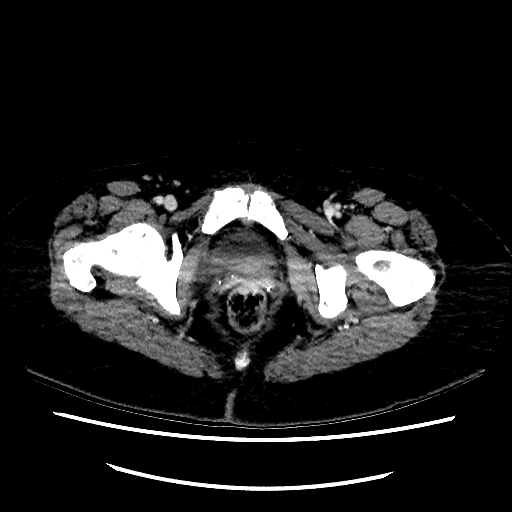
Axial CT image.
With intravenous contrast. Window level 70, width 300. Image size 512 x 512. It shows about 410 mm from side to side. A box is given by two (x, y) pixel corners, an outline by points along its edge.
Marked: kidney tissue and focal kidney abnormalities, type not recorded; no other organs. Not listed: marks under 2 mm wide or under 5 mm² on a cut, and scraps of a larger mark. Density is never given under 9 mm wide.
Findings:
The slice lies below the level of the kidneys, by about 15 cm; no kidney tissue is cut.